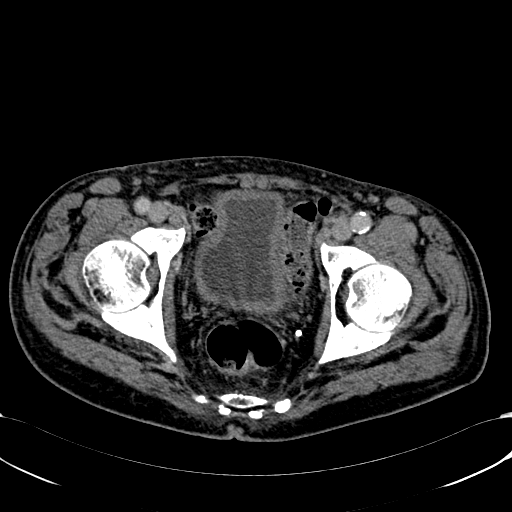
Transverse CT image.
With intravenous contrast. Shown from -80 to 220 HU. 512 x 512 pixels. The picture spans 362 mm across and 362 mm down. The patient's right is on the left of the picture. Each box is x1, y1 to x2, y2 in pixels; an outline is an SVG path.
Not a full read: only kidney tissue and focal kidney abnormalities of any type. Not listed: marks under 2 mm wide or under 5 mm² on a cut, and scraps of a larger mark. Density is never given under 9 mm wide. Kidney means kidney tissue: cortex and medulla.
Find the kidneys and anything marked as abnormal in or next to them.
The slice lies below the level of the kidneys, by about 15 cm; no kidney tissue is cut.